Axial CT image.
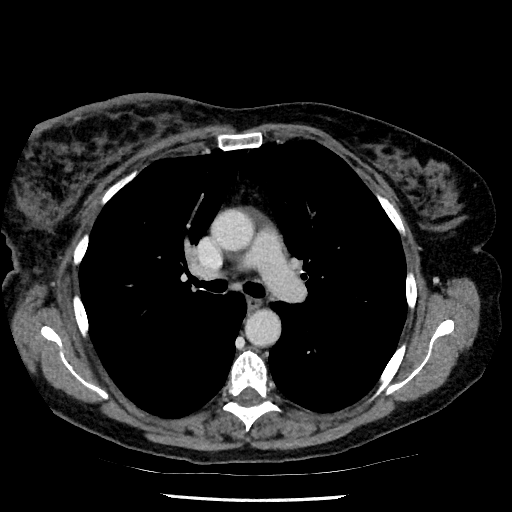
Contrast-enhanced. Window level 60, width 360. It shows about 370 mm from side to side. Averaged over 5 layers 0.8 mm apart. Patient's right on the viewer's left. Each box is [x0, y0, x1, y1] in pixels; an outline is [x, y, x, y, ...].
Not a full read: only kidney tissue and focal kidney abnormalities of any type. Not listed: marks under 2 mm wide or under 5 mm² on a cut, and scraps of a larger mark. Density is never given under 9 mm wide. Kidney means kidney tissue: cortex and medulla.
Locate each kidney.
The slice lies above the level of the kidneys, by roughly 16 cm; no kidney tissue is cut.
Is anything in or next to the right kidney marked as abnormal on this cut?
No.
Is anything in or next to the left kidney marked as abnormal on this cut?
No.